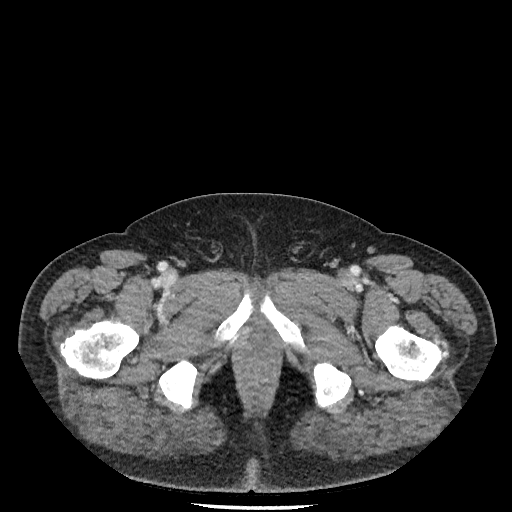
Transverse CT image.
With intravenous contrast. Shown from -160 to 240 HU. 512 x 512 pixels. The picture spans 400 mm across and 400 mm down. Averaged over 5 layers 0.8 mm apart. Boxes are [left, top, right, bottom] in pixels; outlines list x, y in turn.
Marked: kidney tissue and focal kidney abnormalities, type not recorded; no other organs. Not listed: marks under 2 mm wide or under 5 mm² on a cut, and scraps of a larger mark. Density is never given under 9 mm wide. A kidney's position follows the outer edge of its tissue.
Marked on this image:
This slice is about 20 cm below the level of the kidney and shows no kidney.